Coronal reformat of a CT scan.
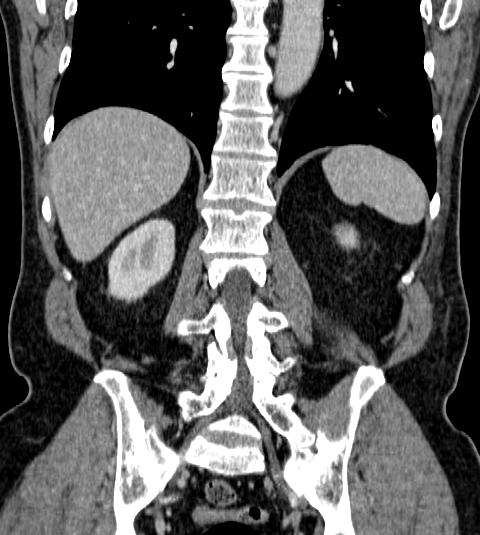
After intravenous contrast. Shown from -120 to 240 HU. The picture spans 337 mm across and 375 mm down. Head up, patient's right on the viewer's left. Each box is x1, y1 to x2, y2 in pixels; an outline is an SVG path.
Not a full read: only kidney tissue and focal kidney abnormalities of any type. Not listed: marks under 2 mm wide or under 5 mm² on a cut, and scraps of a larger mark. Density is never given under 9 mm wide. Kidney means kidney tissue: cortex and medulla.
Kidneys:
Right kidney tissue: outline M153 218H162L167 222L171 223L175 229V245L173 248V261L171 269L161 282L150 289L148 293L135 302H126L117 297H113L109 292V259L112 256L113 251L116 249V247L122 241L123 238L127 237L130 233H132L141 225L150 222Z. Left kidney tissue: outline M337 225H352L355 227L360 237V244L356 248H346L338 242L335 233V229Z.
No focal abnormality is marked in either kidney on this image.